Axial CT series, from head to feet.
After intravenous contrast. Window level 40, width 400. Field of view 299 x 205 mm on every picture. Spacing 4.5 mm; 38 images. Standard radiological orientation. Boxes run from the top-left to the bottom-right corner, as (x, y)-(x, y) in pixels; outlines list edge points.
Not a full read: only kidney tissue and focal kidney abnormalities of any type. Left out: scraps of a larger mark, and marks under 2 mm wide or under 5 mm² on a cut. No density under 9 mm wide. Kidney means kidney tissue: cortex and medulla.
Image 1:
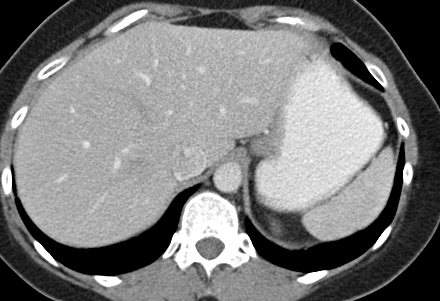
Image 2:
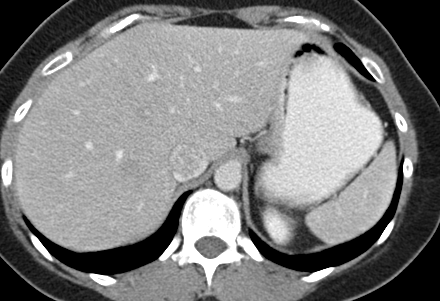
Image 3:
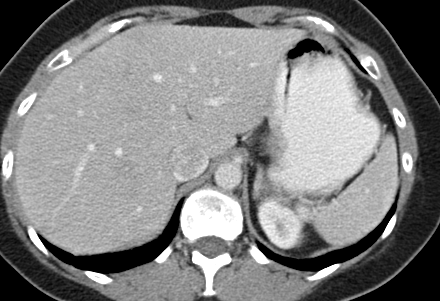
Left kidney: first seen on image 2. Images 1 to 3: no focal abnormality recorded.
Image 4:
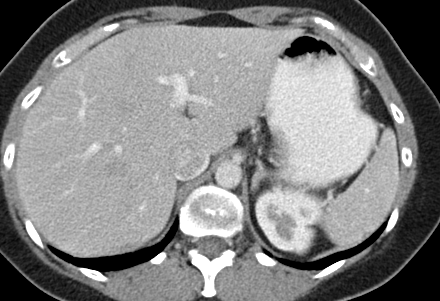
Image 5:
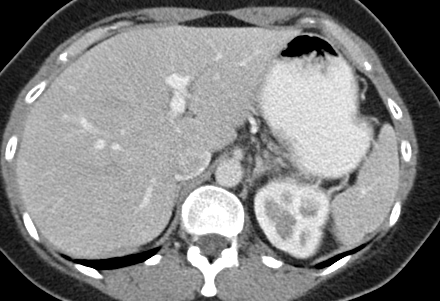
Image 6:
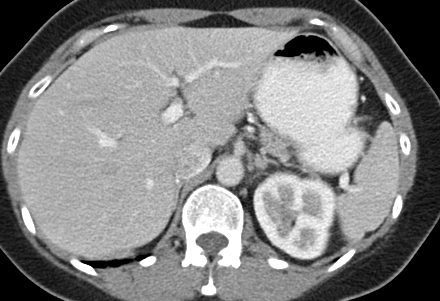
On image 6, left kidney (252, 170)-(337, 261). Images 4 to 6: no focal abnormality recorded.
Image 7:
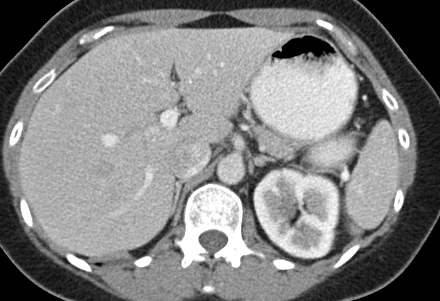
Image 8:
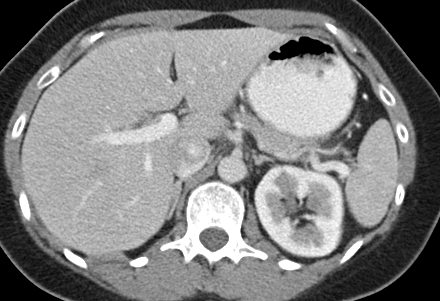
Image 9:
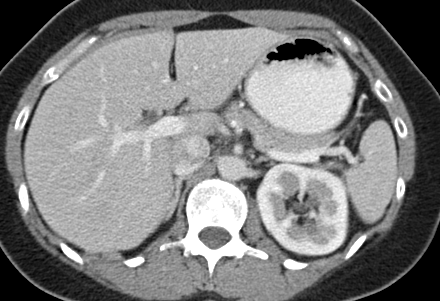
Image 8: left kidney (253, 164)-(345, 258). Images 7 to 9: no focal abnormality recorded.
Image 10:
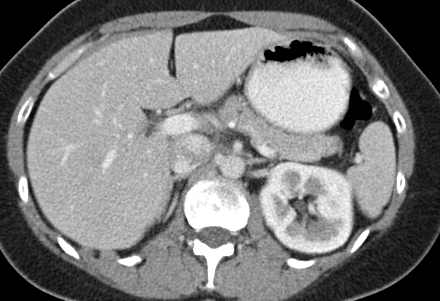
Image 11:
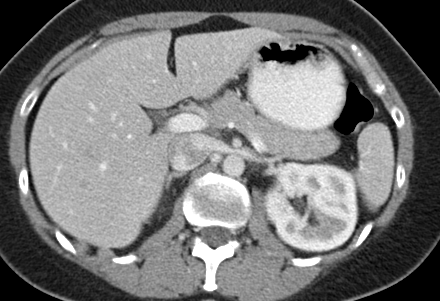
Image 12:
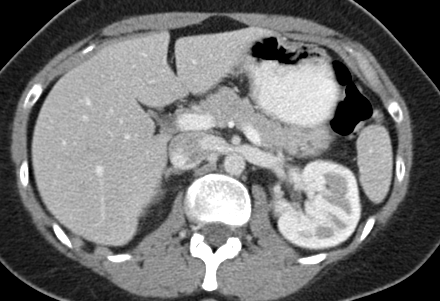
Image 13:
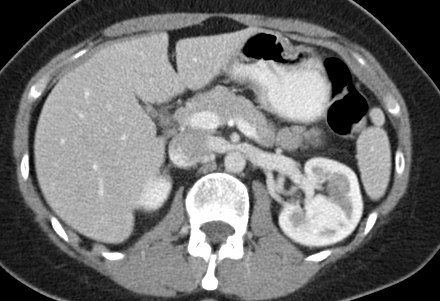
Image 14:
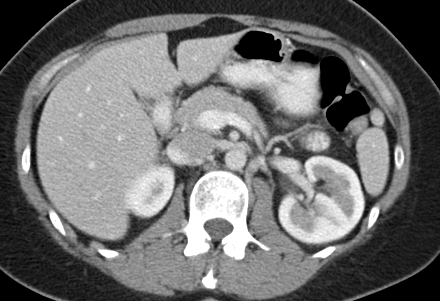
Right kidney: first seen on image 13. Image 13: right kidney (140, 174)-(173, 212) and left kidney (277, 156)-(364, 248). Images 10 to 14: no focal abnormality recorded.
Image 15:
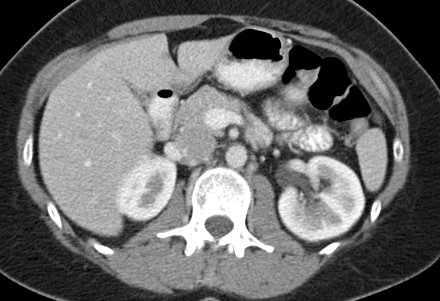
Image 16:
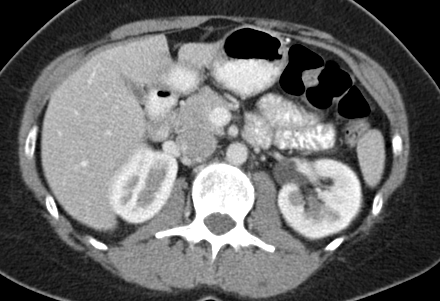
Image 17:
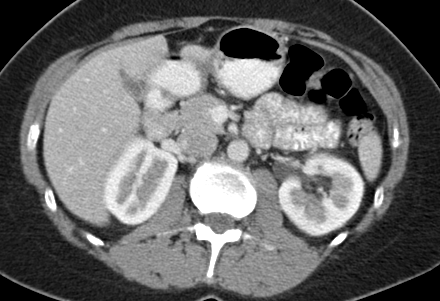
On image 16, right kidney (108, 146)-(180, 225) and left kidney (277, 158)-(363, 241). No focal abnormality is marked on images 15 to 17.
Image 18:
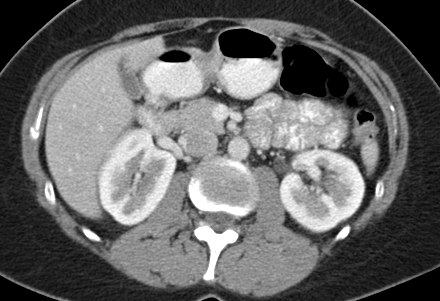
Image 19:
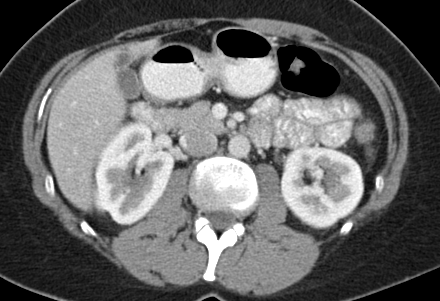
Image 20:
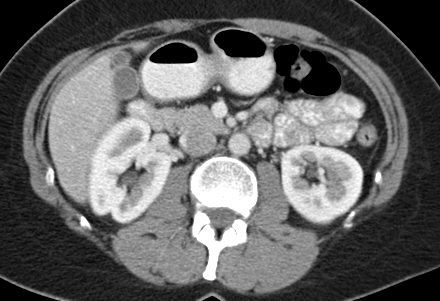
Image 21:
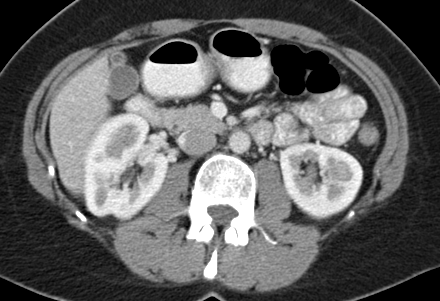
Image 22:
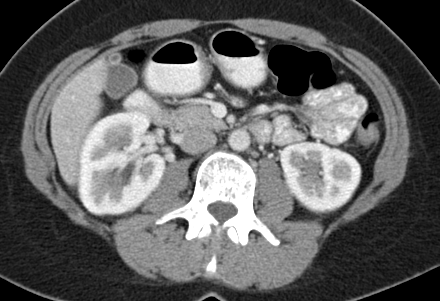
On image 19, right kidney (93, 120)-(176, 227) and left kidney (279, 146)-(366, 229). No focal abnormality is marked on images 18 to 22.
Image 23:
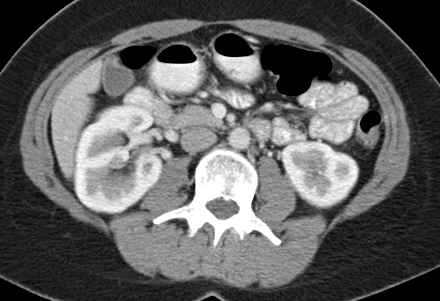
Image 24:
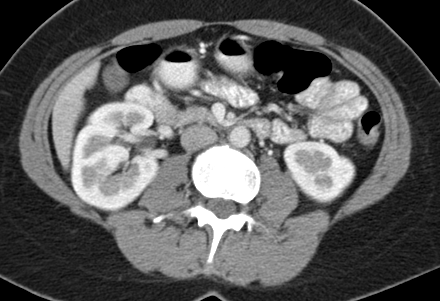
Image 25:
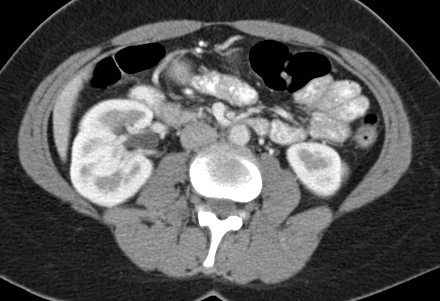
Image 25: right kidney (68, 98)-(155, 208) and left kidney (285, 141)-(344, 199). Images 23 to 25: no focal abnormality recorded.
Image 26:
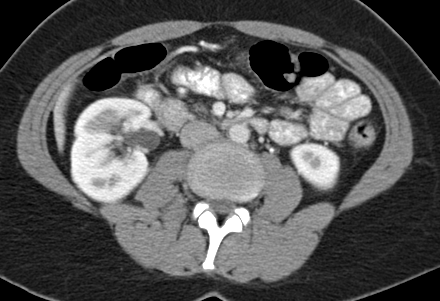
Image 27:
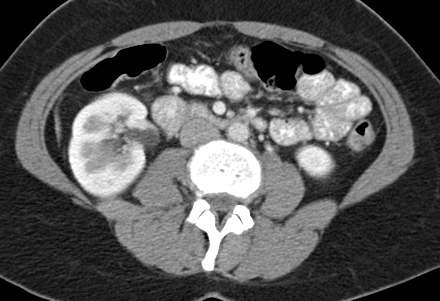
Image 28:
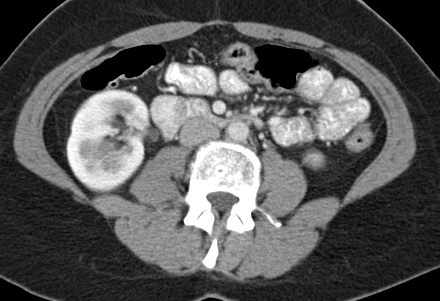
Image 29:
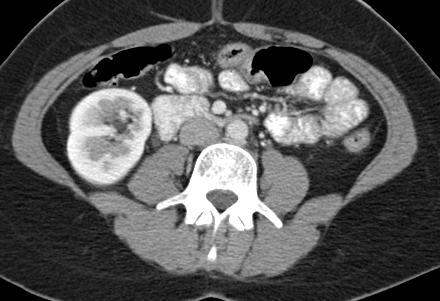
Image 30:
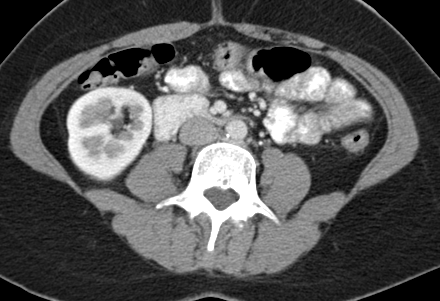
Image 28: right kidney (65, 89)-(151, 193) and left kidney (305, 151)-(325, 169). No focal abnormality is marked on images 26 to 30. The left kidney ends on image 28.
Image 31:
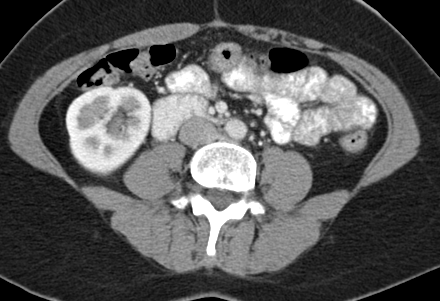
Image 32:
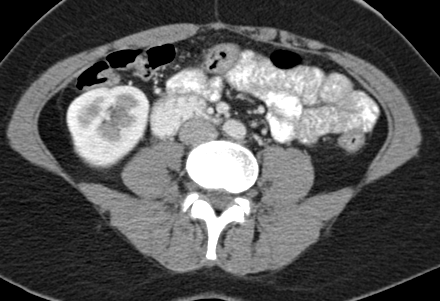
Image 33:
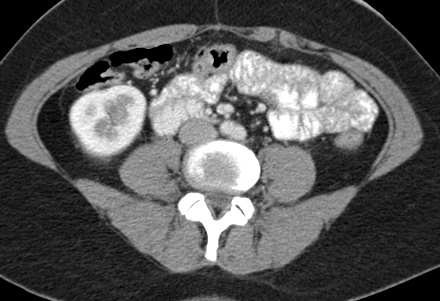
Image 31: right kidney (64, 85)-(152, 175). No focal abnormality is marked on images 31 to 33.
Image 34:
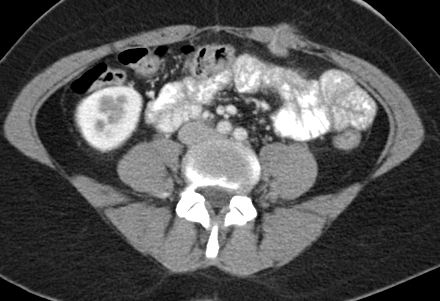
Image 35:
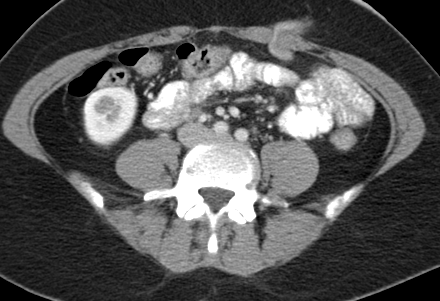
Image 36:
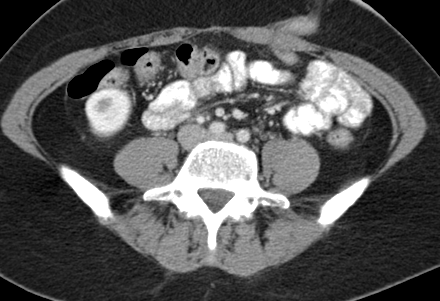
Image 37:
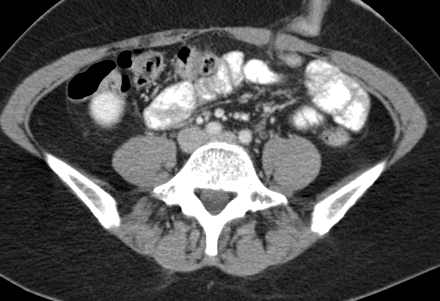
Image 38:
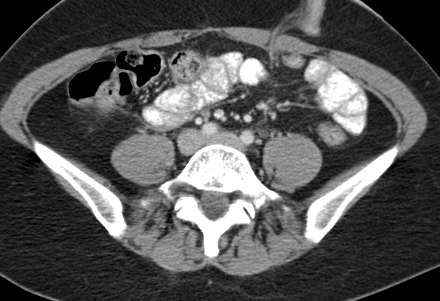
On image 34, right kidney (75, 84)-(143, 152). No focal abnormality is marked on images 34 to 38. The right kidney ends on image 37.
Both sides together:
The right kidney measures about 14 cm from pole to pole (tissue volume about 230 mL), with no marked focal abnormalities.
The left kidney measures about 13.5 cm from pole to pole (tissue volume about 220 mL), with no marked focal abnormalities.